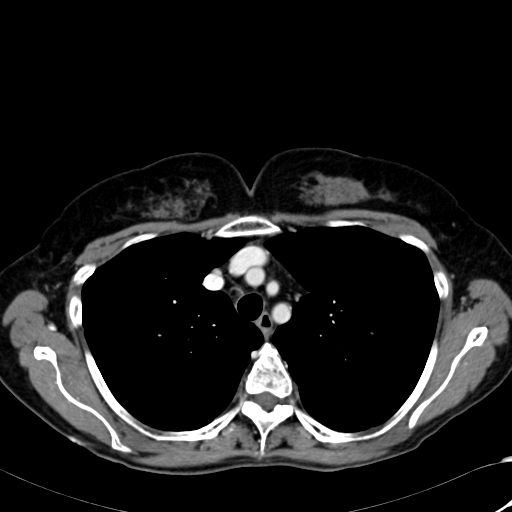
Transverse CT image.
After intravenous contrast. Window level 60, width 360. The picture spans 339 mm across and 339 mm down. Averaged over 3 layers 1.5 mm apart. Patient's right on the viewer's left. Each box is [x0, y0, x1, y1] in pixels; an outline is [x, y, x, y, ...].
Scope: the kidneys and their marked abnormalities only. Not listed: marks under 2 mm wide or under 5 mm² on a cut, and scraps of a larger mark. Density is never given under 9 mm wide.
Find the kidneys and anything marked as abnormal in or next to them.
The slice lies above the level of the kidney, by about 20 cm; no kidney tissue is cut.